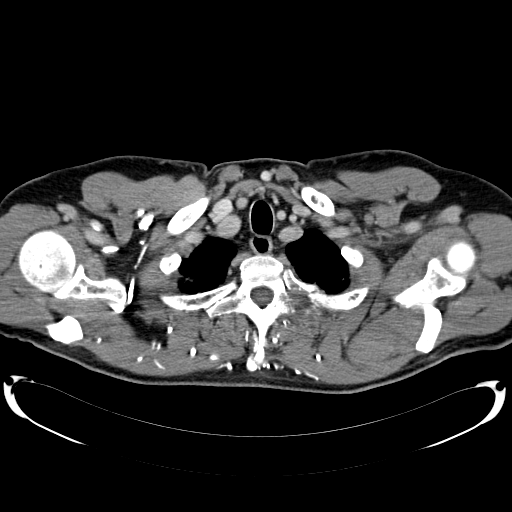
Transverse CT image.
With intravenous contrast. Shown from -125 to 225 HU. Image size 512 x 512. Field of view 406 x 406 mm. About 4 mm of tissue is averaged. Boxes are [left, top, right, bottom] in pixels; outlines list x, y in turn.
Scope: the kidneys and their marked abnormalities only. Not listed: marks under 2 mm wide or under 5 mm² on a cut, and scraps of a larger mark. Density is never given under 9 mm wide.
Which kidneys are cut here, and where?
No kidney is on this slice, which lies about 28 cm above the level of the kidneys.
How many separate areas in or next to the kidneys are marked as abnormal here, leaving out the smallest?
None.